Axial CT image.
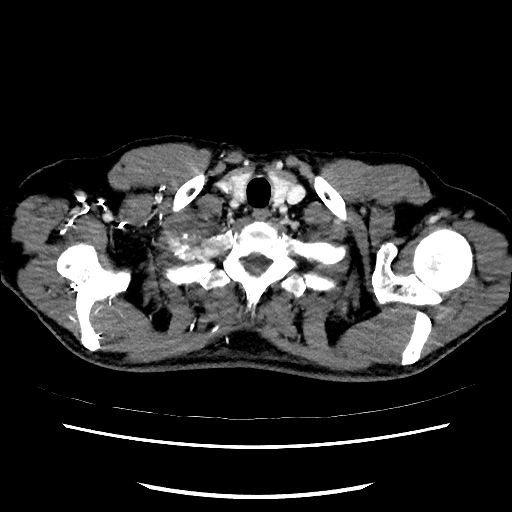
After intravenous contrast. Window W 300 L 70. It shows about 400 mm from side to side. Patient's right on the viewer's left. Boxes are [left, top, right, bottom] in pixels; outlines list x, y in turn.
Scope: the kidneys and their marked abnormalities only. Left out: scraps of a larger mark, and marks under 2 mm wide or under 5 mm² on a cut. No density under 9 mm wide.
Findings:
This slice is roughly 25 cm above the level of the kidneys and shows no kidney.